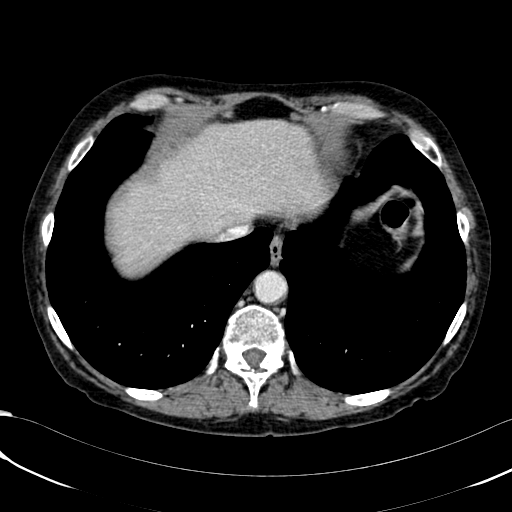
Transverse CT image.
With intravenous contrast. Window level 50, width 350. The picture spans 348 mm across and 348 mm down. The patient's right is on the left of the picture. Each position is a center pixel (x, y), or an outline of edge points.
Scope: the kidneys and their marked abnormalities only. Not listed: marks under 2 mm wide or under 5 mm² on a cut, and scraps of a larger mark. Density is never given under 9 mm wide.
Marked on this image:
No kidney is on this slice, which lies about 4 cm above the level of the kidneys.